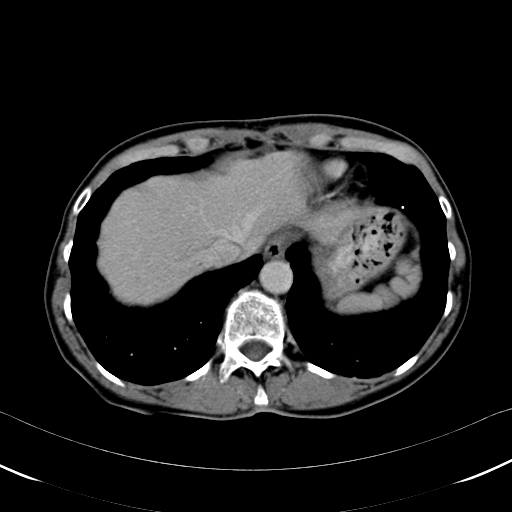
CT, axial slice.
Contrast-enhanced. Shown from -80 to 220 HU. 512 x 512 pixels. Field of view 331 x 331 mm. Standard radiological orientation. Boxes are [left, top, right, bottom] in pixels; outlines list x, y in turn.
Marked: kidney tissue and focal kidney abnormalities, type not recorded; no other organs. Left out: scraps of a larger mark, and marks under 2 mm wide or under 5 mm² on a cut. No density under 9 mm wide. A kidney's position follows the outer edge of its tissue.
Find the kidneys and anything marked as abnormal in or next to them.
The slice lies above the level of the kidneys, by about 4 cm; no kidney tissue is cut.